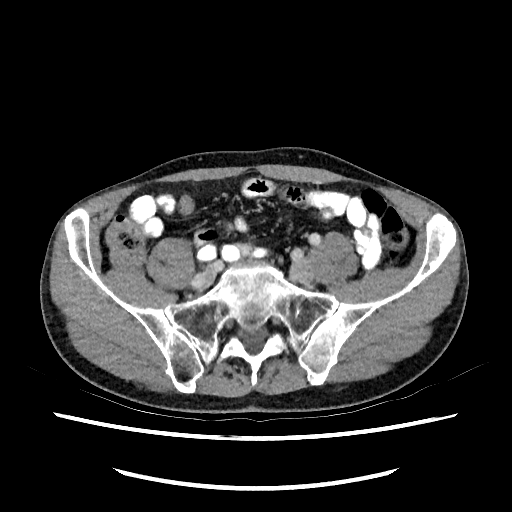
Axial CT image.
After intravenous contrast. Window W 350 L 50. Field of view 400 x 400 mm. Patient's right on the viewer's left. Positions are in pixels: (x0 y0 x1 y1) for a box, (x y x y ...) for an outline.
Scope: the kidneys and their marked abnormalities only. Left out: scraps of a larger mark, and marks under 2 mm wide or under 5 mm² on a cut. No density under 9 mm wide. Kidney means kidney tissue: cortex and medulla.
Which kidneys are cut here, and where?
This slice is roughly 9 cm below the level of the kidneys and shows no kidney.
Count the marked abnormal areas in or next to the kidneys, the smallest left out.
None.